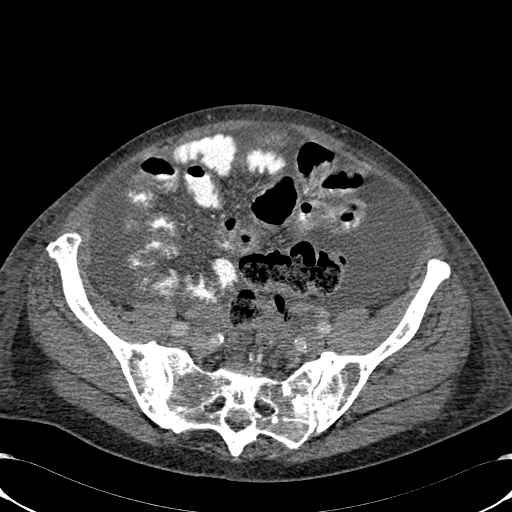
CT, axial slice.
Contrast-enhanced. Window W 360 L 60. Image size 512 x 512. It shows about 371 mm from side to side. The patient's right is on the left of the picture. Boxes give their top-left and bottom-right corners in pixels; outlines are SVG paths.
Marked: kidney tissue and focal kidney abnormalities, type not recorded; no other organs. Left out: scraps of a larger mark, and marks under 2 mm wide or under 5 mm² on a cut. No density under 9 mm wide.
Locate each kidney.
No kidney is on this slice, which lies roughly 7 cm below the level of the kidneys.
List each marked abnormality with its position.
None.